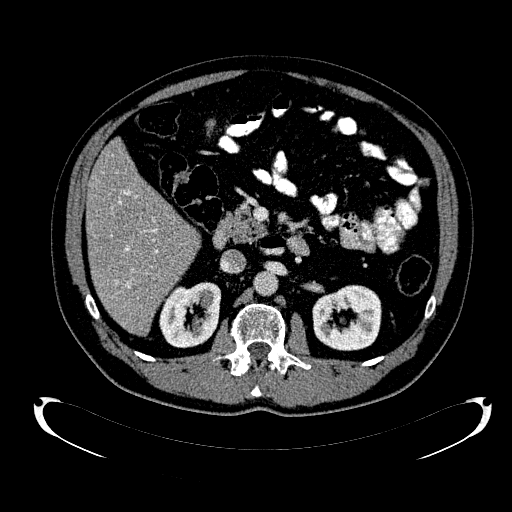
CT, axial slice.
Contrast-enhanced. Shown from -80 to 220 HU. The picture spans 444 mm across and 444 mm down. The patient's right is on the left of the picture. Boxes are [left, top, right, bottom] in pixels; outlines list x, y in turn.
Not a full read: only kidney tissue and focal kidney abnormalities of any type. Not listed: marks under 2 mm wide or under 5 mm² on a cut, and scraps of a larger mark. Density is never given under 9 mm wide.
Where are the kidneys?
Right kidney tissue: outline [204, 282, 213, 283, 217, 285, 221, 290, 220, 314, 217, 328, 214, 334, 202, 344, 188, 348, 176, 348, 167, 342, 160, 328, 159, 318, 163, 306, 169, 296, 177, 287, 184, 286, 185, 288, 191, 289, 193, 286]. Left kidney tissue: outline [350, 285, 363, 286, 376, 293, 381, 305, 381, 324, 378, 335, 371, 345, 361, 349, 341, 350, 332, 348, 317, 338, 313, 322, 313, 307, 320, 298, 335, 294, 342, 288].
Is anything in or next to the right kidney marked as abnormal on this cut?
No. The right kidney shows no marked focal lesion here.
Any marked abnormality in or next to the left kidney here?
No. No focal lesion is recorded in the left kidney on this cut.